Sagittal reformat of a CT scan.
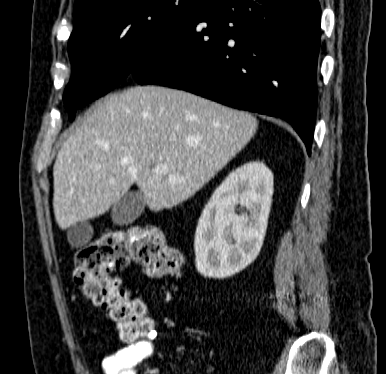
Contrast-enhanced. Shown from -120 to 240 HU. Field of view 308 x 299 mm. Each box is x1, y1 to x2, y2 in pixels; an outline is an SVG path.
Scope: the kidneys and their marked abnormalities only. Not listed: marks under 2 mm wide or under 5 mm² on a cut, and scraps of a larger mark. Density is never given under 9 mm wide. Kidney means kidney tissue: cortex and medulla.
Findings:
Right kidney tissue: x1=192 y1=159 x2=276 y2=280.
The right kidney shows no marked focal lesion here.